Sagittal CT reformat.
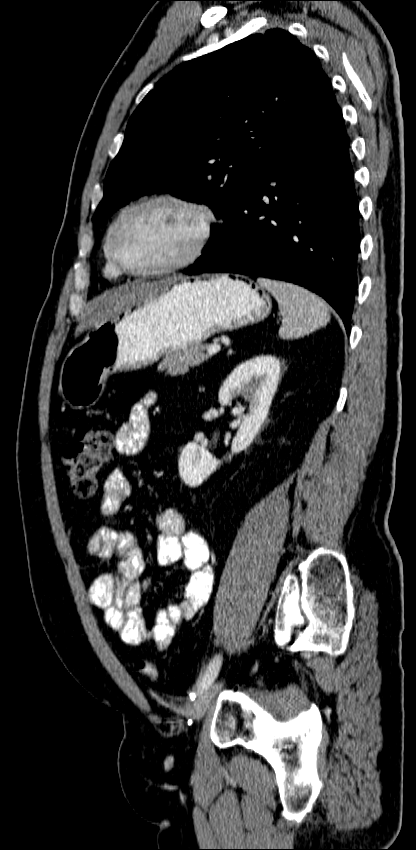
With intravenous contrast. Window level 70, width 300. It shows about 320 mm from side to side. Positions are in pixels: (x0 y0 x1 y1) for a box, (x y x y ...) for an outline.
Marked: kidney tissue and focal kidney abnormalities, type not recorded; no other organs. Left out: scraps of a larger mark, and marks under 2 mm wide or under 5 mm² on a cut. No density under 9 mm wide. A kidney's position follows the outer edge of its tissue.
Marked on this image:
Left kidney tissue: in two parts, outline (189 442 196 442 201 446 204 446 207 451 220 462 218 468 214 468 212 472 206 476 206 479 202 480 196 486 191 486 183 478 179 468 181 452) and outline (258 355 272 355 278 359 281 379 276 394 266 415 266 418 261 424 254 437 252 438 248 447 240 452 234 452 232 450 232 446 237 437 241 419 243 419 247 415 247 407 249 403 245 398 243 397 240 399 234 398 222 405 218 401 218 397 221 386 224 384 225 380 231 372 243 362).
No abnormality is recorded in the left kidney on this cut.